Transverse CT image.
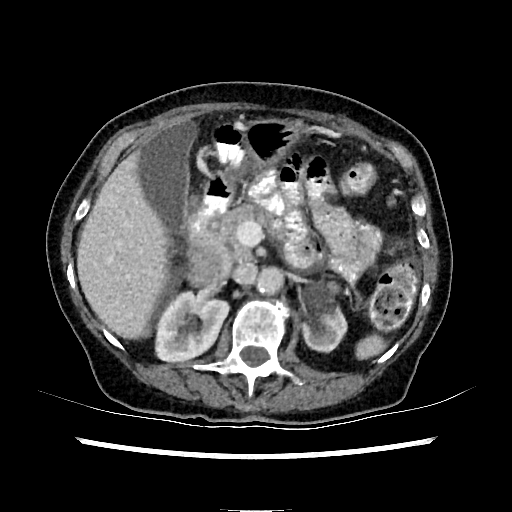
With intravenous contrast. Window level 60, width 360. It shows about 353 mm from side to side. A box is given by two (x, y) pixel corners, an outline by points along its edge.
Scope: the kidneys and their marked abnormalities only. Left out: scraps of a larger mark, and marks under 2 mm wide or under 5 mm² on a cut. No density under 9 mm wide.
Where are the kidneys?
The right renal parenchyma is at (154, 290)-(231, 364). The left renal parenchyma is at (300, 305)-(350, 353); the slice crosses its middle third.
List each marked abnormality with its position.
No abnormality is recorded in either kidney on this cut.